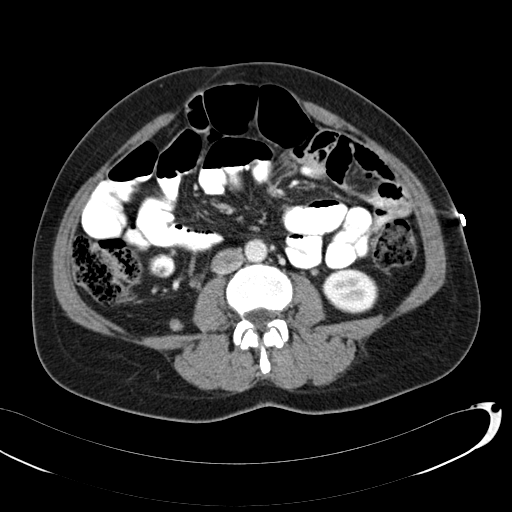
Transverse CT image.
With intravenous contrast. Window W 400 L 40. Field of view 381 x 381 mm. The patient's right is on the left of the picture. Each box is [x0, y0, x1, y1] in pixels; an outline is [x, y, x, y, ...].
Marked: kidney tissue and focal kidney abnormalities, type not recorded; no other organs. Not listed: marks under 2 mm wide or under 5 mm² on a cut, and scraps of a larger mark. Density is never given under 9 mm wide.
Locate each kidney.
The right kidney is not seen on this cut. Left kidney tissue: outline [344, 270, 361, 271, 362, 273, 368, 275, 374, 282, 376, 286, 376, 298, 371, 308, 364, 310, 363, 312, 349, 312, 348, 310, 339, 308, 329, 300, 324, 292, 325, 281, 327, 280, 329, 275, 336, 273, 337, 271], at the level of its lower pole.
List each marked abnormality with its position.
No abnormality is recorded in the left kidney on this cut.